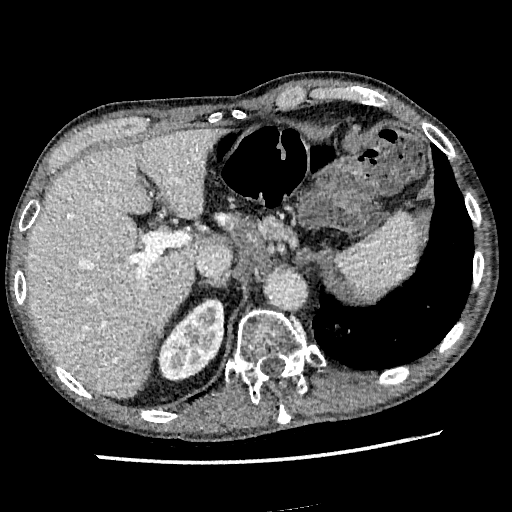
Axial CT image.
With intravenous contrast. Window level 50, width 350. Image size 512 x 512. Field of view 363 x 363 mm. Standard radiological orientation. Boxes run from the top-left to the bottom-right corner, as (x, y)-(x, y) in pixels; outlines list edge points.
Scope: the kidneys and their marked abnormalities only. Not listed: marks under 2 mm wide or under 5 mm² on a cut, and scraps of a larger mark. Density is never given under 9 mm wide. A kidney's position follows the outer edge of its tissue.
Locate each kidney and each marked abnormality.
Right kidney tissue: (157, 298)-(226, 381), cut through its upper pole. No left kidney on this image.
No focal abnormality is marked in the right kidney on this image.